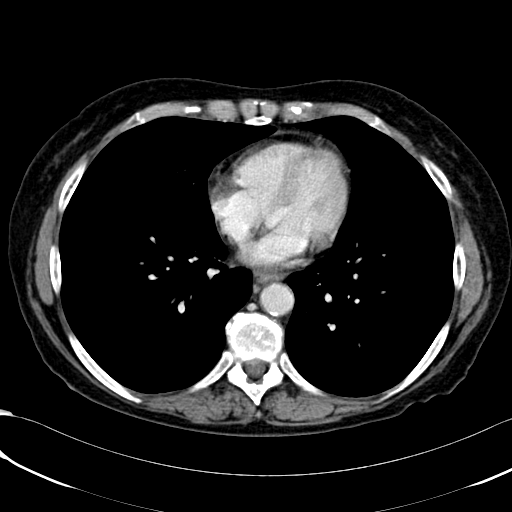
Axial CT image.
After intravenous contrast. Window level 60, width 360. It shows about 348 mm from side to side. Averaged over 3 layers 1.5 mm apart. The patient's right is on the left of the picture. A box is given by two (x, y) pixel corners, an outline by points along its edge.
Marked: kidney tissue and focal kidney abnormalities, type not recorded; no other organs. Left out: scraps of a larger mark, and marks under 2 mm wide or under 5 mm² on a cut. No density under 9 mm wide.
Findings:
This slice is roughly 10 cm above the level of the kidneys and shows no kidney.